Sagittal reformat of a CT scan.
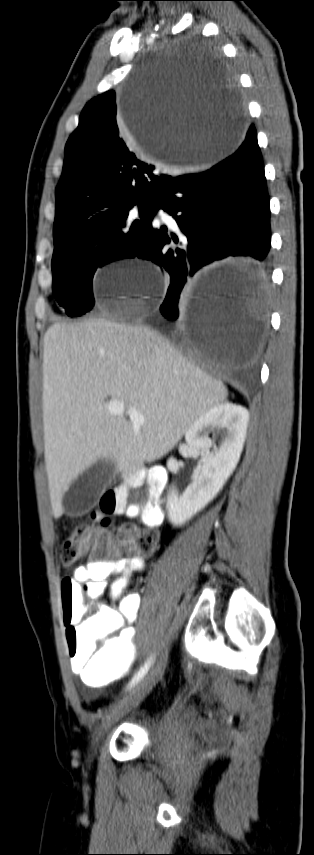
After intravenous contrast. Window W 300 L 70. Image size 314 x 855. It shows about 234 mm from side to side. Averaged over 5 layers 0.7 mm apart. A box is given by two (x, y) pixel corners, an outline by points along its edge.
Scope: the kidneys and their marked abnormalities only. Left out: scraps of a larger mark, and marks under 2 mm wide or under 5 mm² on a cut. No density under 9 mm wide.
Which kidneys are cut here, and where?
The right renal parenchyma is at (164, 401)-(251, 527).
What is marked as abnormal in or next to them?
The right kidney shows no marked focal lesion here.